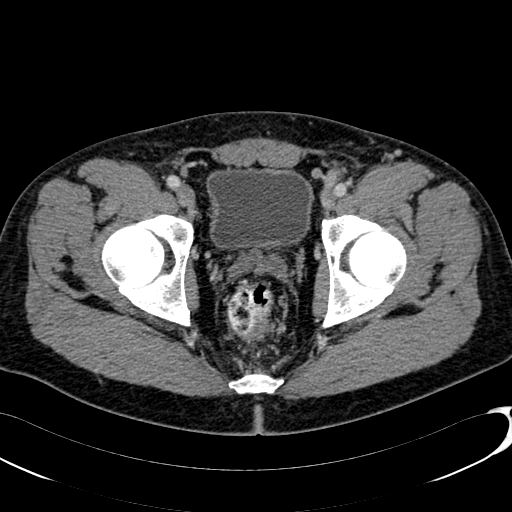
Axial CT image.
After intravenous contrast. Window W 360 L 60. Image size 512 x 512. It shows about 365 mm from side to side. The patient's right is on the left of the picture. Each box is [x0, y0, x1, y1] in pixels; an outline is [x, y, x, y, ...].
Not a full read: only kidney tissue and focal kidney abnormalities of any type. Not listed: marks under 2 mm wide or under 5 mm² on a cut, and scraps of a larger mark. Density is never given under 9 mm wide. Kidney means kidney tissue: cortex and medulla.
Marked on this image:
This slice is roughly 18 cm below the level of the kidneys and shows no kidney.